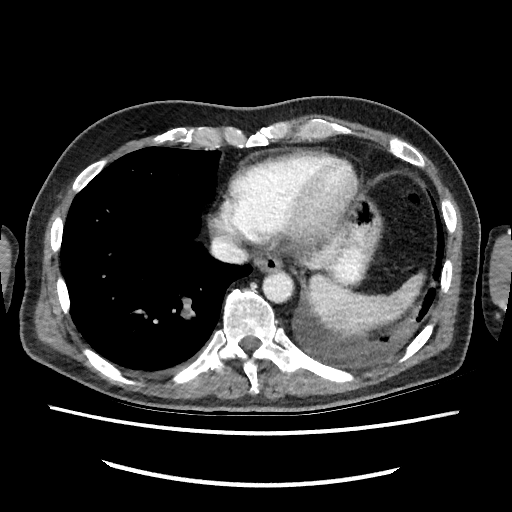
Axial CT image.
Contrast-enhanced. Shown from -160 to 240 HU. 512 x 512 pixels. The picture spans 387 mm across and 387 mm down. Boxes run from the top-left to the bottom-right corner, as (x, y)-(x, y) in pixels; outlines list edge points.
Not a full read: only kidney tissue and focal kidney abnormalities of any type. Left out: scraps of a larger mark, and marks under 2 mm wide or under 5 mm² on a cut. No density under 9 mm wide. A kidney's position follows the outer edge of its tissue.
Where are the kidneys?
This slice is roughly 7 cm above the level of the kidney and shows no kidney.
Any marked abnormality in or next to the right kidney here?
No.
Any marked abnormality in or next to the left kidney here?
No.